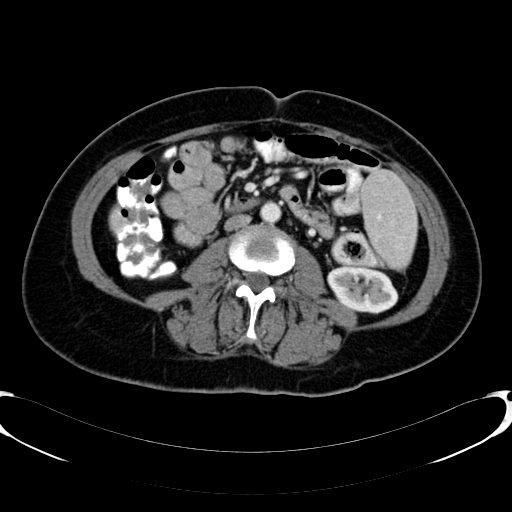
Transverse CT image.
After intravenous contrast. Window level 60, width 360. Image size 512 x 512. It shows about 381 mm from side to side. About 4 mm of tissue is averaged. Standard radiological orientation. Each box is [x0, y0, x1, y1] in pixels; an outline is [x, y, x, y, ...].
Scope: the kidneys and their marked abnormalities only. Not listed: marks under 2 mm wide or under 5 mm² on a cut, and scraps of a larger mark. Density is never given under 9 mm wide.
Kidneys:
The right kidney is not seen on this cut. The left renal parenchyma is at [326, 265, 400, 315], cut through its lower pole.
The left kidney shows no marked focal abnormality here.